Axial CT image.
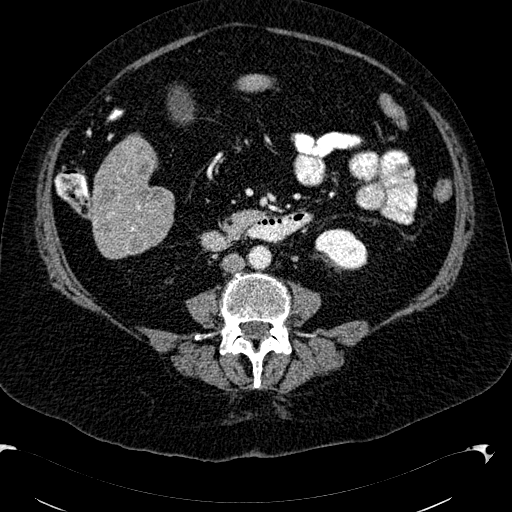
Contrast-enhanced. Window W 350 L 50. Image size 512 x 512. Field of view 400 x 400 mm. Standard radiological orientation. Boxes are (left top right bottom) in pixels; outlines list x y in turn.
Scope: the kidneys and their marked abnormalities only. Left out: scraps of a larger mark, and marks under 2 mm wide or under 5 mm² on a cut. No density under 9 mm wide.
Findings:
No right kidney on this image. Left kidney tissue: (314 227 368 271); the slice crosses its lower pole.
The left kidney shows no marked focal lesion here.